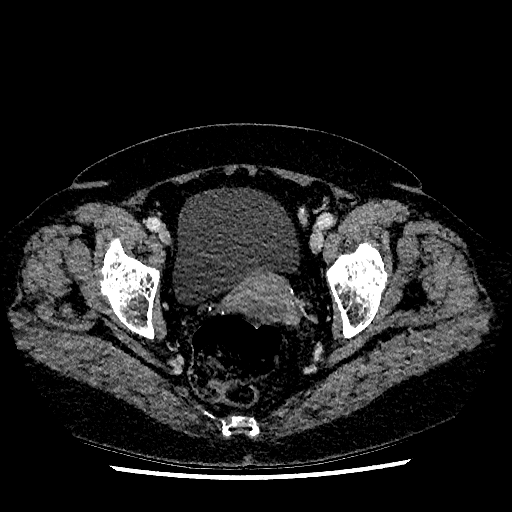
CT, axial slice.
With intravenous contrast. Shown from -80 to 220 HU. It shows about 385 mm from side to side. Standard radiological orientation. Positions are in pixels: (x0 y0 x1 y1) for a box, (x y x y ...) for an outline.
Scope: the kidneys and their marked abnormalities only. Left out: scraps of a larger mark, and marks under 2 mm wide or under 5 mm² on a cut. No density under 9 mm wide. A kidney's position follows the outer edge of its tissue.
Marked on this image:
This slice is roughly 15 cm below the level of the kidneys and shows no kidney.